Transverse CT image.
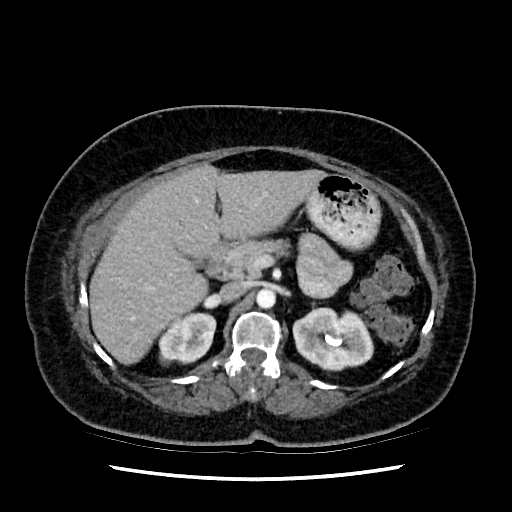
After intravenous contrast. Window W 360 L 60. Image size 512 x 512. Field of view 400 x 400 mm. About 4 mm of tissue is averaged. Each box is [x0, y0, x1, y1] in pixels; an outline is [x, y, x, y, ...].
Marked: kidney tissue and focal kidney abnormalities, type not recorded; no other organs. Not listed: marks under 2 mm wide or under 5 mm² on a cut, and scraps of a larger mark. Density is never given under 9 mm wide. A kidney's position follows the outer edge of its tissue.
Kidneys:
Right kidney tissue: outline [196, 313, 207, 314, 211, 316, 216, 322, 214, 337, 212, 338, 210, 348, 207, 350, 204, 356, 199, 358, 195, 362, 190, 362, 189, 364, 178, 360, 163, 361, 160, 353, 161, 337, 168, 331, 170, 326, 174, 323, 176, 323, 179, 320, 182, 320, 184, 317], cut through its upper third. Left kidney tissue: outline [324, 307, 333, 310, 337, 314, 339, 319, 346, 312, 352, 312, 353, 314, 356, 314, 360, 317, 362, 322, 365, 324, 367, 331, 370, 334, 372, 342, 372, 356, 370, 360, 367, 361, 364, 365, 356, 367, 344, 367, 340, 370, 325, 370, 322, 367, 307, 360, 298, 351, 296, 343, 294, 342, 293, 338, 293, 324, 297, 320, 304, 317, 308, 312, 314, 310, 315, 308].
No focal abnormality is marked in either kidney on this image.